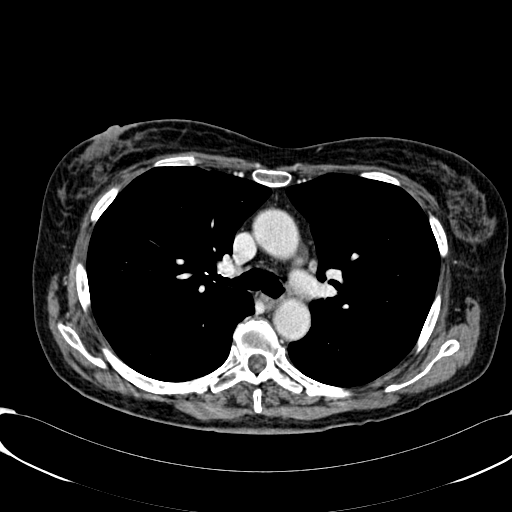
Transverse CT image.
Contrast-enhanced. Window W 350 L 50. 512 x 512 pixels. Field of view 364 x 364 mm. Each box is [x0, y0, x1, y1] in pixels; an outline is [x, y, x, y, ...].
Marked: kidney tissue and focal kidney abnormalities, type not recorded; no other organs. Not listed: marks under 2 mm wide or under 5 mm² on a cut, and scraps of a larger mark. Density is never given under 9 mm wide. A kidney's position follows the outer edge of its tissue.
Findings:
This slice is roughly 19 cm above the level of the kidneys and shows no kidney.